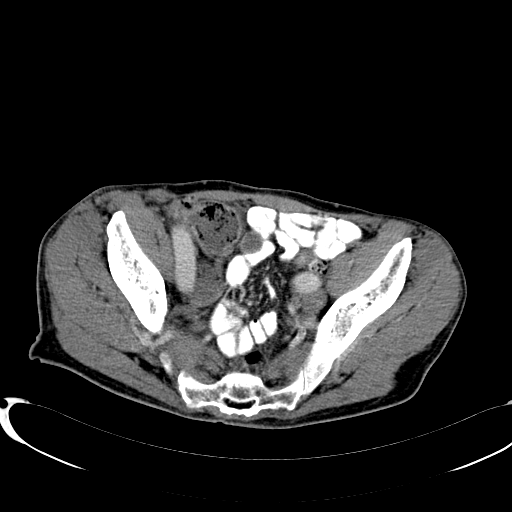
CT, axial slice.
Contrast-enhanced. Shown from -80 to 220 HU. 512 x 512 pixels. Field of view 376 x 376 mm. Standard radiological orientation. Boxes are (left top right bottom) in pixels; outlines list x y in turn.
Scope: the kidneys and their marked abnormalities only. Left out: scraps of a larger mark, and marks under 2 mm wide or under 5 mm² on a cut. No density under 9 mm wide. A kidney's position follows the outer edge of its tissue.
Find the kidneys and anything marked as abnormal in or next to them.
The slice lies below the level of the kidneys, by about 13 cm; no kidney tissue is cut.